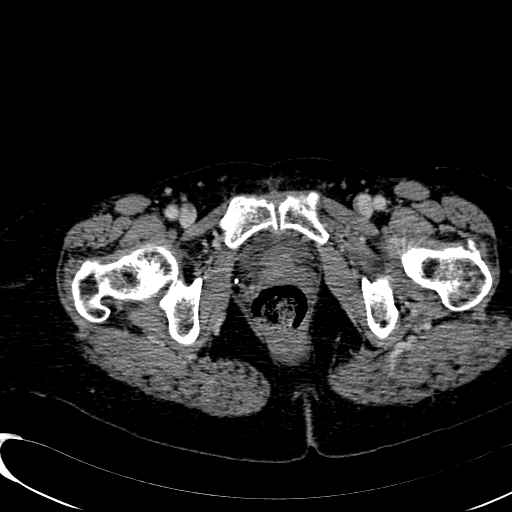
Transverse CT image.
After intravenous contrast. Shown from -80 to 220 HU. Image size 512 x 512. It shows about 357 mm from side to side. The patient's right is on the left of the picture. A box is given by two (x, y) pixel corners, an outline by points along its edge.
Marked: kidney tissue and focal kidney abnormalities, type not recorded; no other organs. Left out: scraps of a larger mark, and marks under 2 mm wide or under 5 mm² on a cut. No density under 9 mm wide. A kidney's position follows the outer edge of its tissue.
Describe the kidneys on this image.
This slice is roughly 18 cm below the level of the kidneys and shows no kidney.